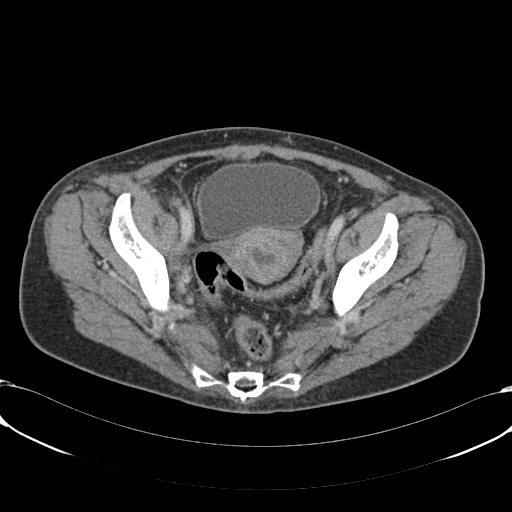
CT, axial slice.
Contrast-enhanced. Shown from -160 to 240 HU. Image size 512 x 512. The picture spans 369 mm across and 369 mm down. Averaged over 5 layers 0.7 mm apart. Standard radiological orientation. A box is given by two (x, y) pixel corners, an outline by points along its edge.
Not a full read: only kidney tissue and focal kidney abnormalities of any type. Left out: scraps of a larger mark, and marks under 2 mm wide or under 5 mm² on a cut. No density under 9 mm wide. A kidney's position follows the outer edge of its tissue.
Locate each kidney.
The slice lies below the level of the kidneys, by about 11 cm; no kidney tissue is cut.
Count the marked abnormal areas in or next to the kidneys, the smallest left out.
None.